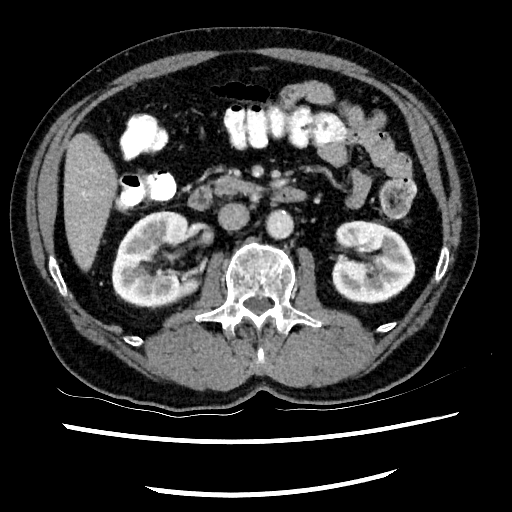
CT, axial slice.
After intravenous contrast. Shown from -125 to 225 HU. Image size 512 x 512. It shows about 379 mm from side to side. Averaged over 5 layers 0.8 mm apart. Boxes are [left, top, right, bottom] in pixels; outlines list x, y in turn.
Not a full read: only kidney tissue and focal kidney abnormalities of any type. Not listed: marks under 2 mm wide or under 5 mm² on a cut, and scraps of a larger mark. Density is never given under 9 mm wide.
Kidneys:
Right kidney tissue: [110, 210, 202, 309]. Left kidney [330, 220, 417, 305]; the slice crosses its interpolar region.
No focal abnormality is recorded in either kidney on this cut.